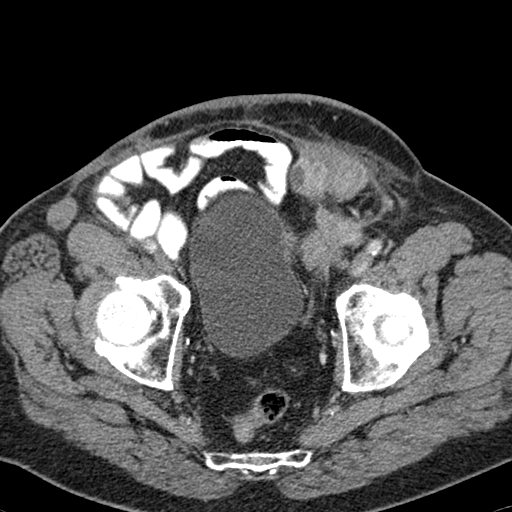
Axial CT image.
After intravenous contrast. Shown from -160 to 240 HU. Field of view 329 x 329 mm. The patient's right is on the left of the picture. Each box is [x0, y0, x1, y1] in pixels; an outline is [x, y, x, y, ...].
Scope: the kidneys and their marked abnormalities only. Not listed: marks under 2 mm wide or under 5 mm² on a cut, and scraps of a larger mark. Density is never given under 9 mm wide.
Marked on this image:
This slice is about 13 cm below the level of the kidneys and shows no kidney.